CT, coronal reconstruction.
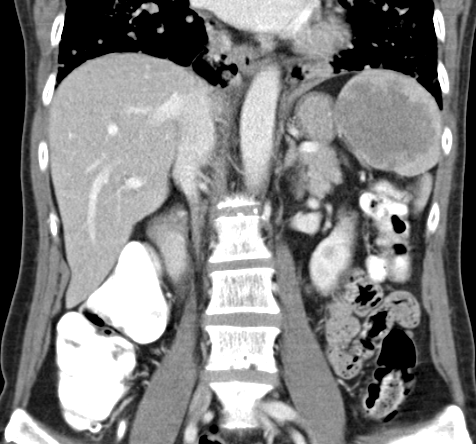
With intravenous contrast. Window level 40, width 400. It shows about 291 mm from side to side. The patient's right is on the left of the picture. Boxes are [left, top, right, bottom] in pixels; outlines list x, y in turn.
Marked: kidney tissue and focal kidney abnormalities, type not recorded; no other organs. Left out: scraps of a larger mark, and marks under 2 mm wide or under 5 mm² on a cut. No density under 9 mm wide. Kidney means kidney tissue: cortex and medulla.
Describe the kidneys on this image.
The right renal parenchyma is at [164, 239, 184, 275]. Left kidney tissue: [308, 221, 356, 295].
No focal lesion is recorded in either kidney on this cut.